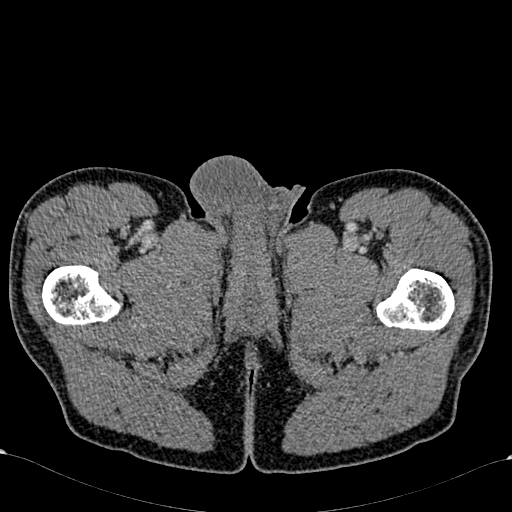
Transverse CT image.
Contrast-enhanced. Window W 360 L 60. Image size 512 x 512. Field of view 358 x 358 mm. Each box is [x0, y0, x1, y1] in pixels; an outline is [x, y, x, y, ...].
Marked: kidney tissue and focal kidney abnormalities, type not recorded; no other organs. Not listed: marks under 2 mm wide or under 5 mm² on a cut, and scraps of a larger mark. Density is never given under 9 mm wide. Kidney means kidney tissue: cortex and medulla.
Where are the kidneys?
This slice is about 24 cm below the level of the kidney and shows no kidney.
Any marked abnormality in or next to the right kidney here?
No.
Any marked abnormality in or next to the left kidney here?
No.